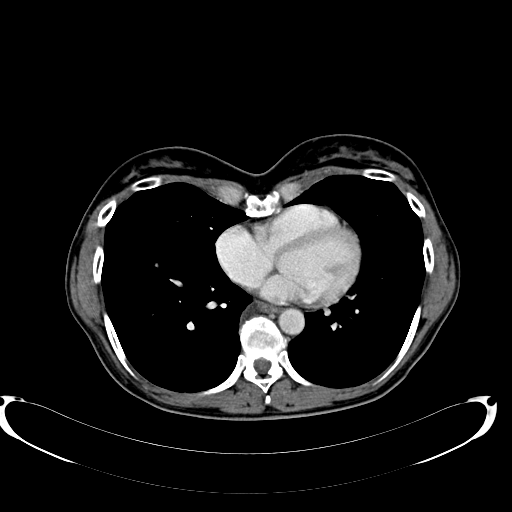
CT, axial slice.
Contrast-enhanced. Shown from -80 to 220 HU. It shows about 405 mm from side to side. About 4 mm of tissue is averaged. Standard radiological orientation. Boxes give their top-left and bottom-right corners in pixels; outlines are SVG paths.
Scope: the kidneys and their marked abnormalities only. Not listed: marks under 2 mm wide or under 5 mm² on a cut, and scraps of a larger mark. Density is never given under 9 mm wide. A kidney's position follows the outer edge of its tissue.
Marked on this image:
This slice is about 9 cm above the level of the kidney and shows no kidney.